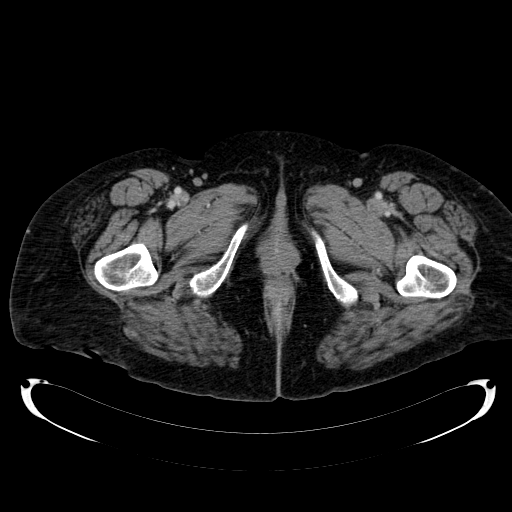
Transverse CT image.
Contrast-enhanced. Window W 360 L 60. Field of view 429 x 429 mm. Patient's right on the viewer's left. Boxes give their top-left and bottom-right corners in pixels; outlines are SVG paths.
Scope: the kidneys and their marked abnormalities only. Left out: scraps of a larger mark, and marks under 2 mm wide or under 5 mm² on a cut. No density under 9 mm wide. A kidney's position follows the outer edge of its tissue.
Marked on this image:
The slice lies below the level of the kidney, by roughly 22 cm; no kidney tissue is cut.